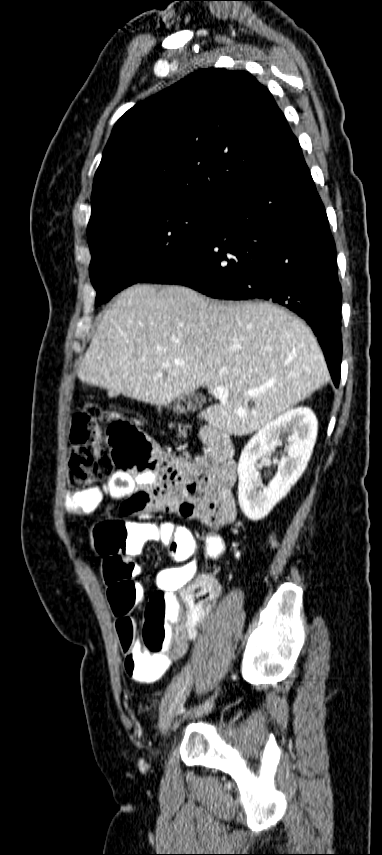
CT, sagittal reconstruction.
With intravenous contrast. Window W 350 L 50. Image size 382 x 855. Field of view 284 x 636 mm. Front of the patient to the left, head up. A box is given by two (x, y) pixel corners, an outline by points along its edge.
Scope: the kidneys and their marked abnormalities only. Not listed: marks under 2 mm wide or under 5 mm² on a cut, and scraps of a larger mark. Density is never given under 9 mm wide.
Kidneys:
Right kidney tissue: outline (299, 405) (304, 405) (310, 409) (315, 414) (318, 420) (318, 435) (316, 437) (315, 447) (312, 451) (309, 462) (305, 467) (304, 473) (301, 475) (296, 484) (285, 495) (285, 497) (277, 503) (271, 513) (260, 522) (252, 522) (251, 520) (246, 518) (240, 507) (238, 498) (238, 462) (240, 460) (242, 450) (250, 440) (250, 438) (255, 435) (269, 421) (272, 421) (279, 417) (282, 413) (286, 413) (290, 409) (294, 409).
No focal lesion is recorded in the right kidney on this cut.